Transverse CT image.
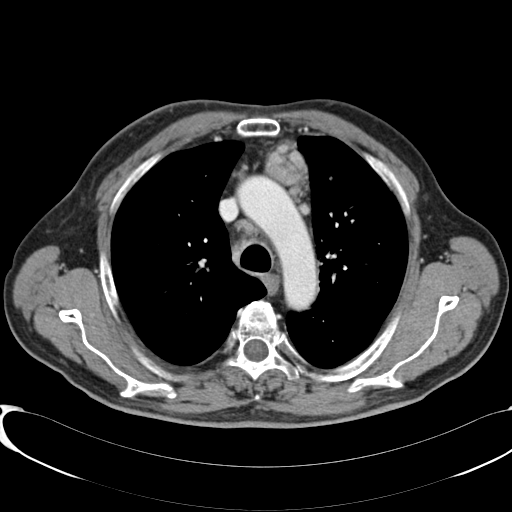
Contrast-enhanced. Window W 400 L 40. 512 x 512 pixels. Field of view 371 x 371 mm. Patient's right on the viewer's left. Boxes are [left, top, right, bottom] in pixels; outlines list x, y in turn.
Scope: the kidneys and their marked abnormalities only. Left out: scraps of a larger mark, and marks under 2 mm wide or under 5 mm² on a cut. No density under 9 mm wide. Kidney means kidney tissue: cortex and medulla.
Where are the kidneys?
No kidney is on this slice, which lies about 18 cm above the level of the kidneys.
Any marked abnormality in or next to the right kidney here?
No.
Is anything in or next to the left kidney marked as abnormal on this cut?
No.